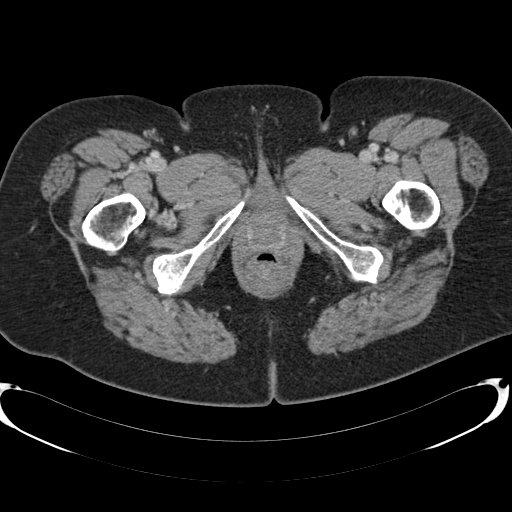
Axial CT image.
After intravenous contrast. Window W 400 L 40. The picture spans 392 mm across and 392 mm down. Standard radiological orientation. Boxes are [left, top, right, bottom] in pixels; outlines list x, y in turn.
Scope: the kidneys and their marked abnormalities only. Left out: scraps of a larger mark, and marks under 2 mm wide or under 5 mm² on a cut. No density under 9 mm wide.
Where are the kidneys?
The slice lies below the level of the kidneys, by roughly 20 cm; no kidney tissue is cut.
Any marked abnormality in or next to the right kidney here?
No.
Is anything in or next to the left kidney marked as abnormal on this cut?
No.